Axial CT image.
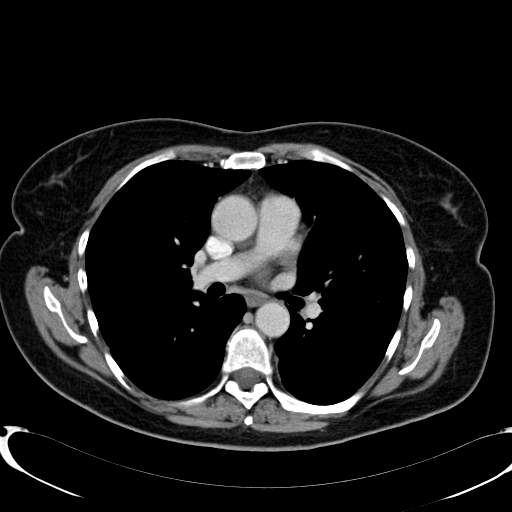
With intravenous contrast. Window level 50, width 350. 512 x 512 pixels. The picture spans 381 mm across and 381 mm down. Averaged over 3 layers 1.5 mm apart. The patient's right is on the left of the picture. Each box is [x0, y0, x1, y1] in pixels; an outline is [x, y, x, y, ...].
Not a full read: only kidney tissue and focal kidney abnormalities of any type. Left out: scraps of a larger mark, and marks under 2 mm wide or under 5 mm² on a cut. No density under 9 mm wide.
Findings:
No kidney is on this slice, which lies roughly 14 cm above the level of the kidneys.